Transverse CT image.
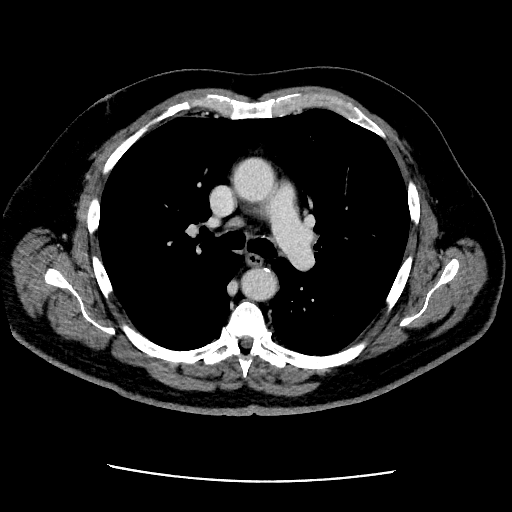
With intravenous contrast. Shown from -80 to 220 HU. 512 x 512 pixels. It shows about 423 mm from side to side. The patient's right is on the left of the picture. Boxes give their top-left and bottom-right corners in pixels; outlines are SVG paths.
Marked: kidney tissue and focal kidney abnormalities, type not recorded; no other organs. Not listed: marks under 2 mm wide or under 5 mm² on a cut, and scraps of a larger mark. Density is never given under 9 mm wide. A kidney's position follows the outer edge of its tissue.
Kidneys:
The slice lies above the level of the kidneys, by about 16 cm; no kidney tissue is cut.